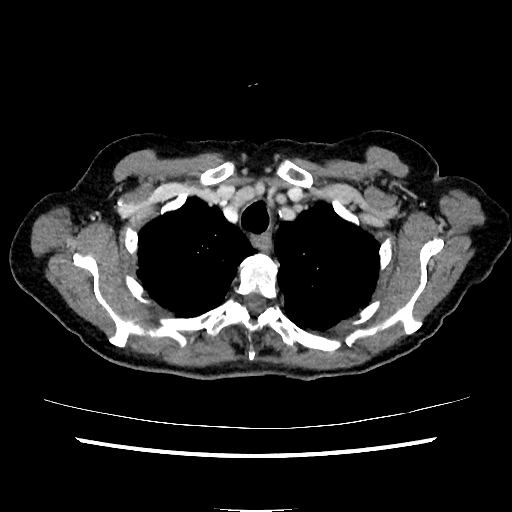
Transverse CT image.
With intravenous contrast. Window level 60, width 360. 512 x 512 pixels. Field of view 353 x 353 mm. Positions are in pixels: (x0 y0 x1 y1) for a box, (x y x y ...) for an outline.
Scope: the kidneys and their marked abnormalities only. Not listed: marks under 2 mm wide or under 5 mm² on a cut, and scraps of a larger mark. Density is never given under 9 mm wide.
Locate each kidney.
The slice lies above the level of the kidneys, by roughly 22 cm; no kidney tissue is cut.
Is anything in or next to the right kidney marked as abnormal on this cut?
No.
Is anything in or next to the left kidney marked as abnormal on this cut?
No.